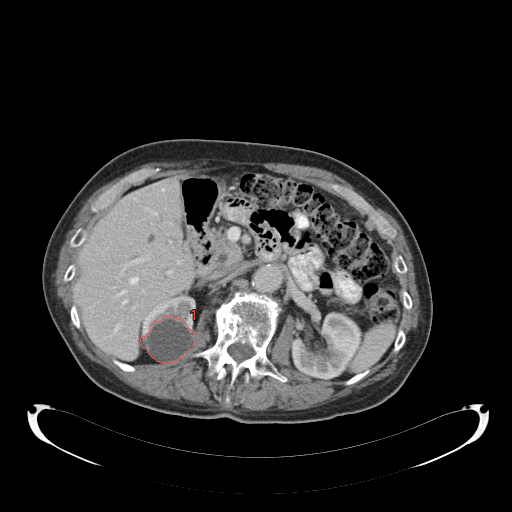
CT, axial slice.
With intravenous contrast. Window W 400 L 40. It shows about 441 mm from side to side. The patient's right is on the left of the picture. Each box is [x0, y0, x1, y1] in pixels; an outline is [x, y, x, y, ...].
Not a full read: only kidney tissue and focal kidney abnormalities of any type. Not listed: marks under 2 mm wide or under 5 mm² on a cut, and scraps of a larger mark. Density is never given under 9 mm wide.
Right kidney tissue: outline [183, 295, 188, 295, 186, 296, 193, 299, 196, 304, 196, 311, 192, 325, 192, 332, 184, 325, 183, 322, 177, 321, 173, 318, 166, 318, 160, 323, 155, 323, 153, 325, 151, 332, 144, 339, 143, 326, 146, 314, 163, 300, 167, 298, 177, 298], at the level of its upper pole. Left kidney tissue: outline [332, 312, 342, 313, 343, 315, 351, 318, 358, 325, 361, 333, 361, 339, 356, 349, 355, 355, 346, 366, 344, 372, 337, 377, 330, 379, 318, 379, 316, 377, 304, 375, 295, 367, 293, 356, 291, 355, 292, 344, 297, 338, 301, 339, 304, 345, 311, 351, 326, 353, 327, 343, 322, 336, 322, 325, 326, 315].
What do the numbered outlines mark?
1. Abnormality of the right kidney, posterior part, 46 x 38 mm, mean about 10 HU, near water density, darker than the nearby kidney tissue (about 95 HU).